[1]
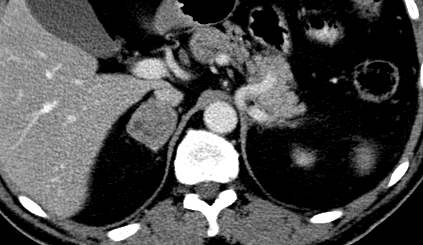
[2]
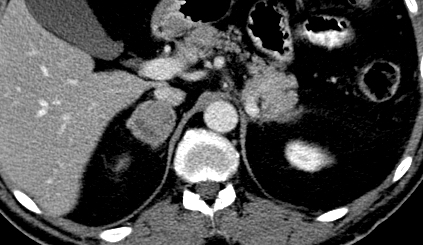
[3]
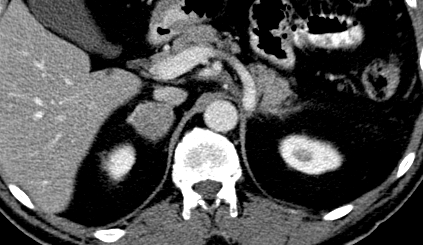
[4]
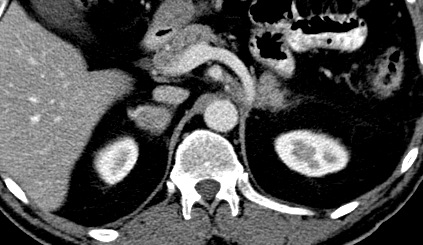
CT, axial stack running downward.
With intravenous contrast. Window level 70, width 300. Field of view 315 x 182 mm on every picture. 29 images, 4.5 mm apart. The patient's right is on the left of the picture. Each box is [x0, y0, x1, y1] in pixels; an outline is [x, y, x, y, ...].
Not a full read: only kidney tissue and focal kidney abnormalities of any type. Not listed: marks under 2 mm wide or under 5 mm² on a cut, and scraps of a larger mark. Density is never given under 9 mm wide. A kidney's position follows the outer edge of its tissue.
The left kidney comes into view on image 1. The right kidney comes into view on image 3. On image 1, left kidney [291, 148, 315, 167]. Images 1 to 4: no focal lesion recorded.
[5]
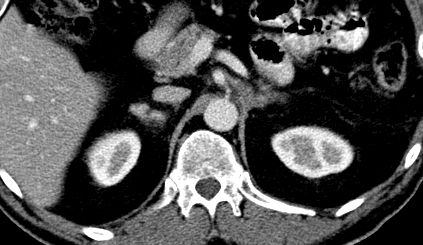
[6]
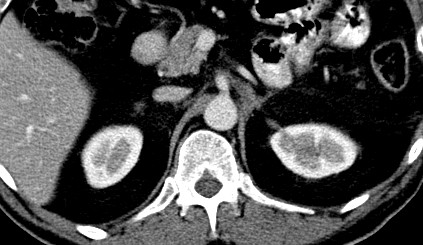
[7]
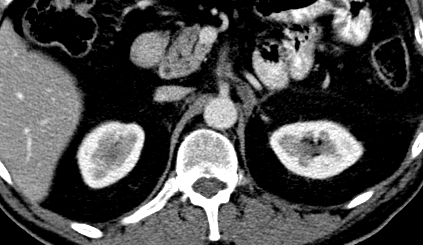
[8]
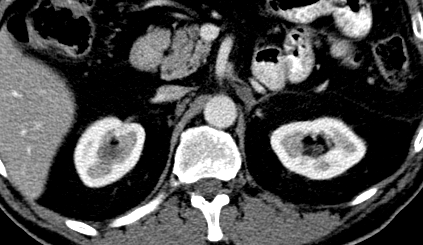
Image 5: right kidney [87, 130, 143, 187] and left kidney [271, 124, 355, 181]. 7 x 6 mm focal lesion of the left kidney, posterior upper pole, on images 7 to 8, widest on image 8 at [320, 161, 331, 173].
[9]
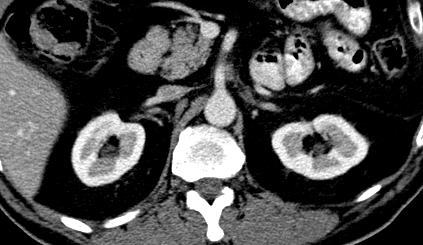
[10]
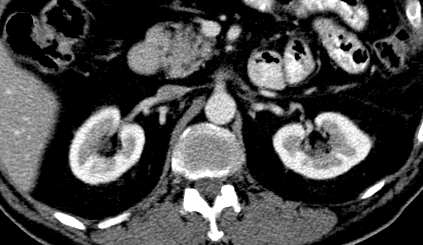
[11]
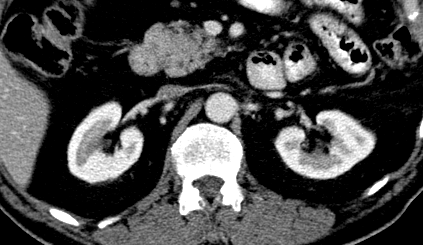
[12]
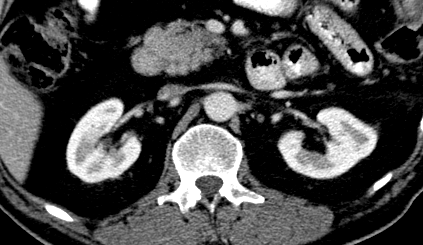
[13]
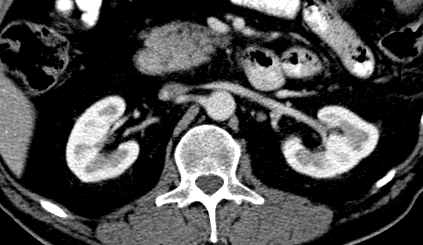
Image 10: right kidney [68, 107, 147, 186] and left kidney [271, 111, 373, 181].
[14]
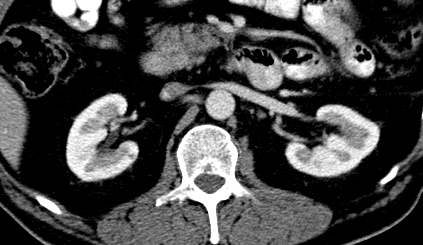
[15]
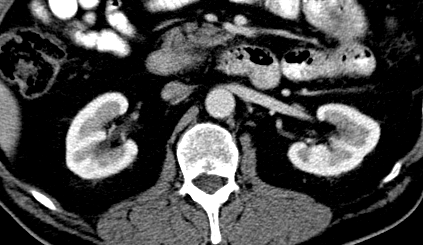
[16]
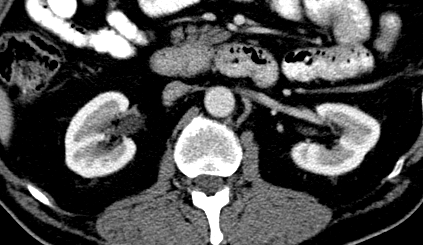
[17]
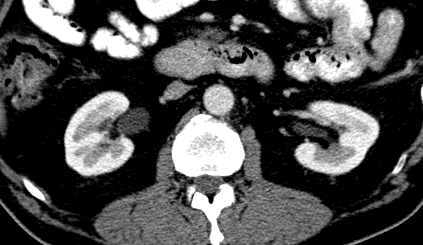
Image 14: right kidney [64, 92, 140, 183] and left kidney [283, 103, 382, 179]. The right kidney has a focal lesion of 6 x 4 mm, medial mid portion, on image 14 at [128, 153, 137, 161].
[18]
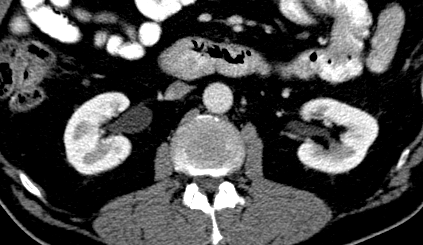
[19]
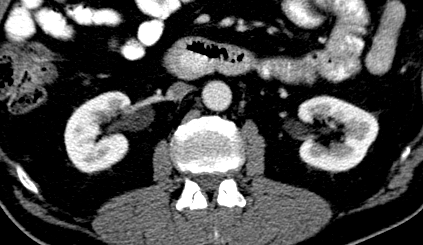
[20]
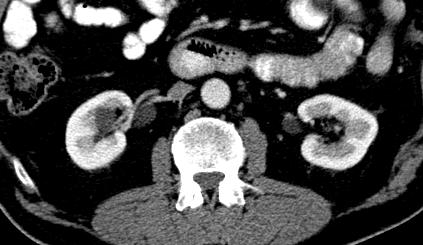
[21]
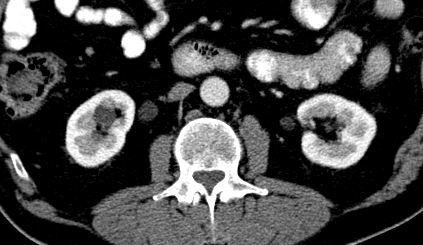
Image 19: right kidney [63, 89, 132, 174] and left kidney [296, 95, 380, 174].
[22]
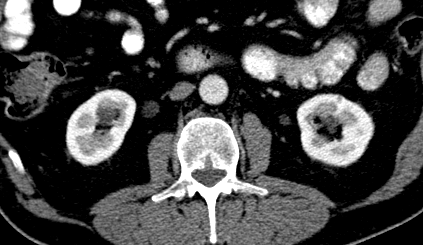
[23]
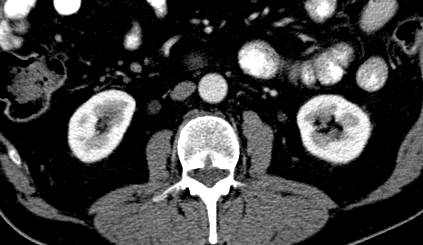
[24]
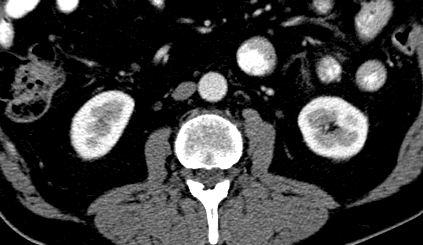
On image 23, right kidney [67, 87, 138, 164] and left kidney [295, 92, 373, 166]. Focal lesion of the left kidney, anterior lower pole, 5 x 5 mm, on image 22 at [335, 95, 344, 104].
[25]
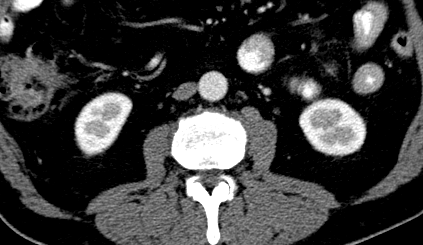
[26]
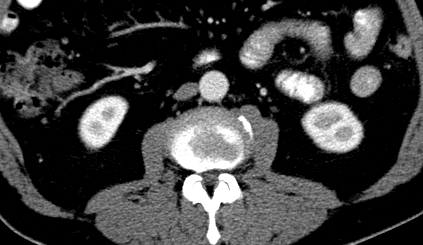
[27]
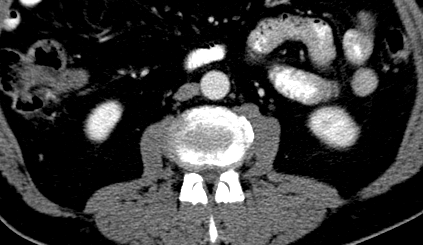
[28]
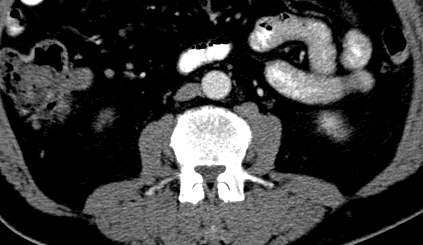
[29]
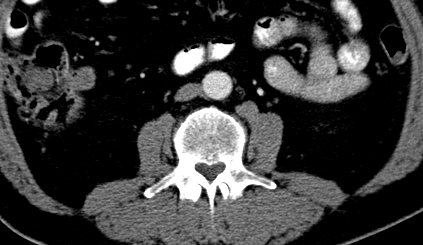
Images 25 to 29: no focal lesion recorded. Right kidney: last seen on image 27. The left kidney ends on image 28.
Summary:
Right kidney: about 12.5 cm long, about 190 mL of kidney tissue, one marked focal lesion seen on these images.
Left kidney: about 13 cm long, about 210 mL of kidney tissue, two marked focal lesions.